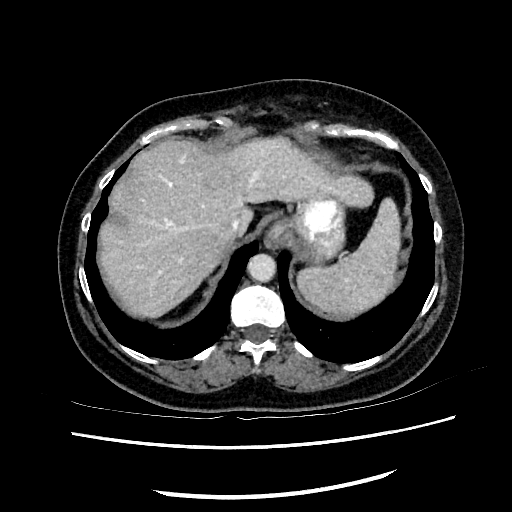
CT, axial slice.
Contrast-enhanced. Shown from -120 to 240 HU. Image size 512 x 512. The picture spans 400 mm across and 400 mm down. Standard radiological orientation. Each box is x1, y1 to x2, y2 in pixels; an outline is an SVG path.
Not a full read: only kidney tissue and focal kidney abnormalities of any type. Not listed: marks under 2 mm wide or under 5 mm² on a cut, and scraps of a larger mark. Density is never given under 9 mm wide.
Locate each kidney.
No kidney is on this slice, which lies less than 3 cm above the level of the kidneys.
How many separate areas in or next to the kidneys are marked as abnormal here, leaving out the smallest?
None.